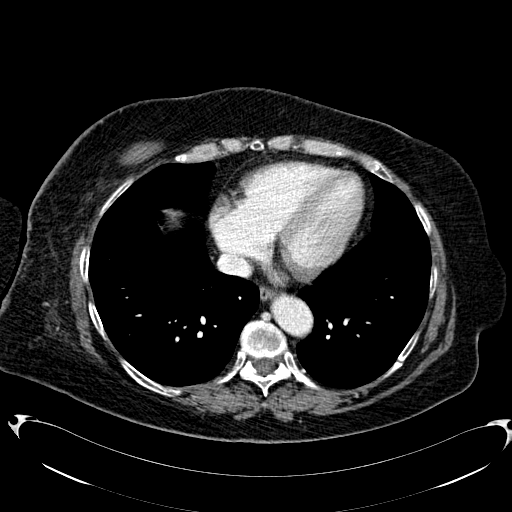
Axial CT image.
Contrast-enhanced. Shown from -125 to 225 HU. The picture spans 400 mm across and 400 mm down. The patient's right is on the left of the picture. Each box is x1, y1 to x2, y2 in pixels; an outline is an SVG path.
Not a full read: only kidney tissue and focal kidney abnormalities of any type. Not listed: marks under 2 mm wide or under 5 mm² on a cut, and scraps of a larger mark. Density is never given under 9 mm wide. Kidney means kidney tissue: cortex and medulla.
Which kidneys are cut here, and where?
This slice is roughly 8 cm above the level of the kidneys and shows no kidney.
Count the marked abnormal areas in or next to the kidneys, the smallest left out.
None.